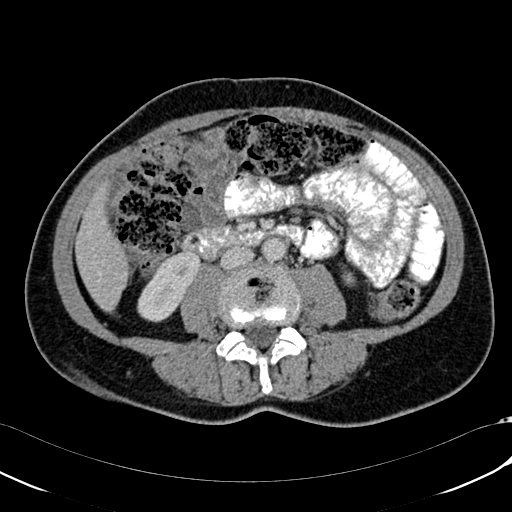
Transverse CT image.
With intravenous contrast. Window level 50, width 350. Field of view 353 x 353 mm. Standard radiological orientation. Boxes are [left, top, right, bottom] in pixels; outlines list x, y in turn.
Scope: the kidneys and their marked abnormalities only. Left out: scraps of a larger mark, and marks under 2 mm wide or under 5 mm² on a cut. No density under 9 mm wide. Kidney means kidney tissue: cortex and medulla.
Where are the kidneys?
Right kidney tissue: outline [180, 254, 191, 254, 196, 256, 199, 259, 199, 268, 180, 300, 178, 306, 172, 314, 161, 321, 154, 321, 150, 318, 143, 317, 139, 313, 139, 302, 145, 287, 164, 262, 169, 258], at the level of its lower third. Left kidney tissue: [343, 272, 356, 286].
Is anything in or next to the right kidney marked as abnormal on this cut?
No. No focal abnormality is marked in the right kidney on this image.
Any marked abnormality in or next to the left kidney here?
No. The left kidney shows no marked focal lesion here.